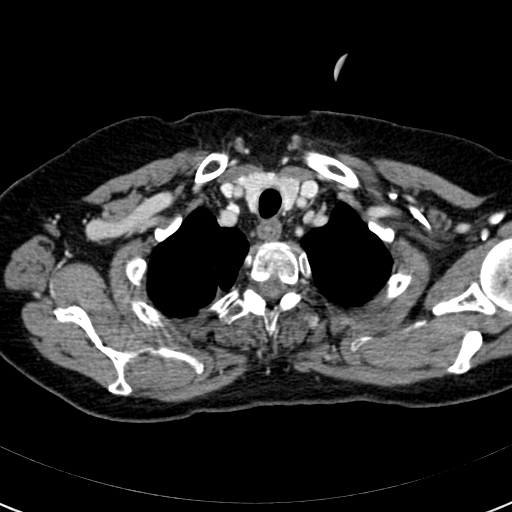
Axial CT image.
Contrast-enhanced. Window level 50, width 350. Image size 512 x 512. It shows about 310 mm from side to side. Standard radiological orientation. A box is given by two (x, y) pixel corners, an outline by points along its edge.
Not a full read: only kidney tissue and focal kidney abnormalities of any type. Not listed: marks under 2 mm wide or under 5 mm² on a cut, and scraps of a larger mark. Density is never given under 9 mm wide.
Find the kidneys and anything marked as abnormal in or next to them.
The slice lies above the level of the kidneys, by roughly 23 cm; no kidney tissue is cut.